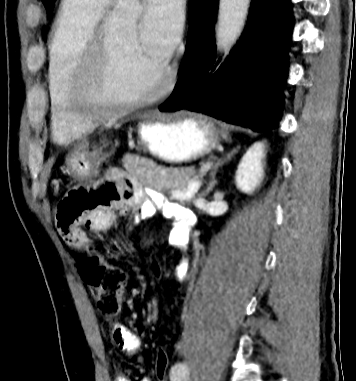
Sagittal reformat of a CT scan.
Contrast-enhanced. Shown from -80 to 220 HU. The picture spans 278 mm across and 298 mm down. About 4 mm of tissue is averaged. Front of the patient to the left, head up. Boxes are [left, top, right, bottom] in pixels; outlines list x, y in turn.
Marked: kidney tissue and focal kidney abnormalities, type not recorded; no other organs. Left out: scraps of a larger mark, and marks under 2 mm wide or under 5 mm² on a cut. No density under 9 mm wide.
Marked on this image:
Left kidney tissue: [234, 140, 267, 194].
The left kidney shows no marked lesion here.